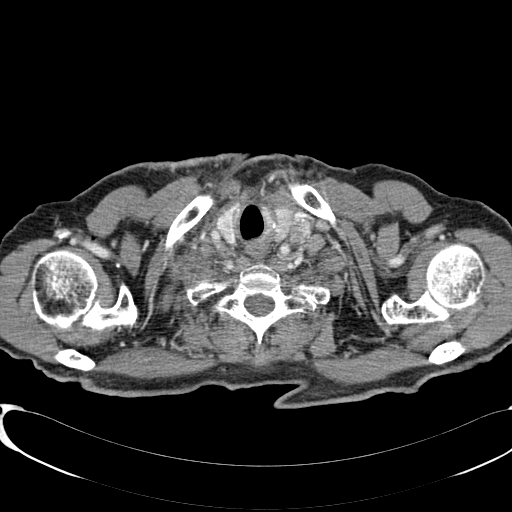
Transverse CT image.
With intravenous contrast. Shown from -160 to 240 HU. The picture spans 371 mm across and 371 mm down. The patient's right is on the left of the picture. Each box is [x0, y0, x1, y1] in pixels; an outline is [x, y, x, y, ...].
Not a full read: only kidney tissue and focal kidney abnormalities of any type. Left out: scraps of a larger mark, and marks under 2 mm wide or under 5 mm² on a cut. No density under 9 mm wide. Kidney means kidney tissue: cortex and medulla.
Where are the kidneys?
This slice is roughly 24 cm above the level of the kidneys and shows no kidney.
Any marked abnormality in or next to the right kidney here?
No.
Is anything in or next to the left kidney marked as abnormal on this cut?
No.